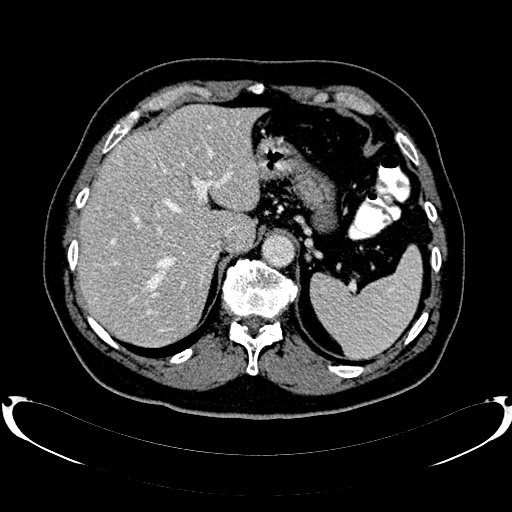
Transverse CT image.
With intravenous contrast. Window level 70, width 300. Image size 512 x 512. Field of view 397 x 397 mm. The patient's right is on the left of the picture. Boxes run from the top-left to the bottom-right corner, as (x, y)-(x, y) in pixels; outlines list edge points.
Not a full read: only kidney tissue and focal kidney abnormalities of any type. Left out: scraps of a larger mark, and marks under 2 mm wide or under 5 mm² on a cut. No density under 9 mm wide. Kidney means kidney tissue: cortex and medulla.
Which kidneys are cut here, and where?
The slice lies above the level of the kidneys, by about 3 cm; no kidney tissue is cut.
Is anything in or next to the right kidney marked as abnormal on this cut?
No.
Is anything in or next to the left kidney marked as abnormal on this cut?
No.